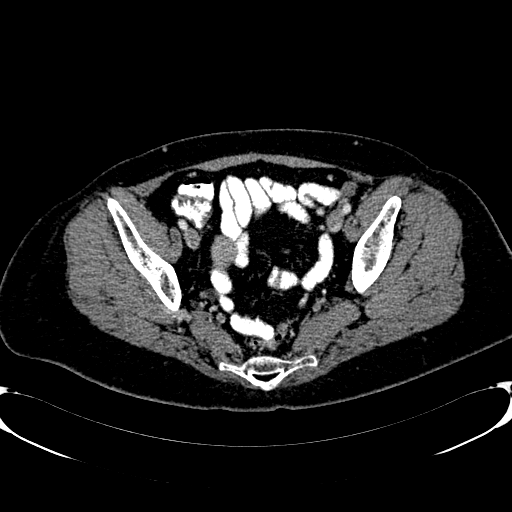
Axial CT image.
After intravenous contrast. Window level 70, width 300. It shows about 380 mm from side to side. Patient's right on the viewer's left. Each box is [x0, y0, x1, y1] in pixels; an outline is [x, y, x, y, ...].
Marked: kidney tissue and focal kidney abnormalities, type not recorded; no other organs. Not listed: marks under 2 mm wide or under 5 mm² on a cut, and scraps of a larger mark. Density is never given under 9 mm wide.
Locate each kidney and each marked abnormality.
No kidney is on this slice, which lies about 10 cm below the level of the kidney.